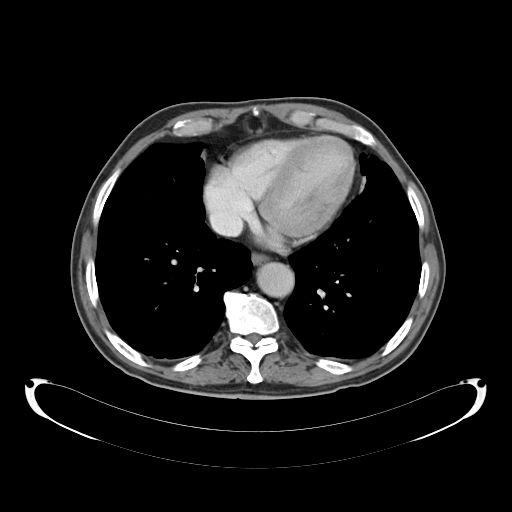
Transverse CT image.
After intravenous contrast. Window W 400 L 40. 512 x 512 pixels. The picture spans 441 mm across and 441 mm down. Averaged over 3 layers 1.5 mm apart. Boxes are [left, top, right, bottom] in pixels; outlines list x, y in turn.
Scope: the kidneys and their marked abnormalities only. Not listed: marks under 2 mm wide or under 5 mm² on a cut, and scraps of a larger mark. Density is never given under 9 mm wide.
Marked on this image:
No kidney is on this slice, which lies roughly 6 cm above the level of the kidneys.